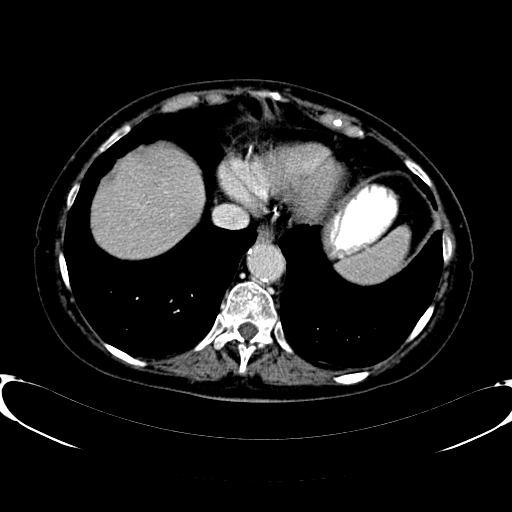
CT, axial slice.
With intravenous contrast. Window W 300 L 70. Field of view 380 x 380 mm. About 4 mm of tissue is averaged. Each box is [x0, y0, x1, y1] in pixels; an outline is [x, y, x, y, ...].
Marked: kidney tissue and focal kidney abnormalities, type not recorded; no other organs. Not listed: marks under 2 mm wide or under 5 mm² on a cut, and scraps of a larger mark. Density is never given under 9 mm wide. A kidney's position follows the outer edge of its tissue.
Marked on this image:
This slice is about 9 cm above the level of the kidney and shows no kidney.